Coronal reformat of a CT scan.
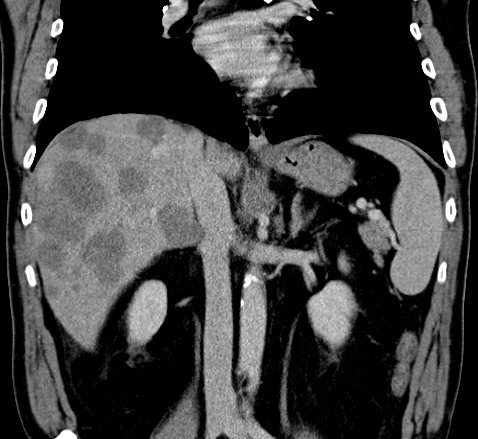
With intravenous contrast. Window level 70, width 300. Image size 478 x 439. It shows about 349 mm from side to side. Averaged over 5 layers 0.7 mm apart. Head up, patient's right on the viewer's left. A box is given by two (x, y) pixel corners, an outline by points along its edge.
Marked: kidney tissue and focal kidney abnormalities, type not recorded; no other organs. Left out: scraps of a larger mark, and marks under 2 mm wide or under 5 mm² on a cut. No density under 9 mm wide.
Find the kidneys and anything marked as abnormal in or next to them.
The right renal parenchyma is at (127, 279)-(169, 347). Left kidney tissue: in two parts, outline (336, 281) (344, 285) (350, 291) (354, 301) (354, 310) (350, 318) (350, 328) (348, 336) (345, 341) (337, 348) (332, 347) (325, 340) (316, 334) (313, 329) (308, 311) (308, 304) (312, 296) (322, 290) (327, 284) and (336, 254)-(350, 273).
No abnormality is recorded in either kidney on this cut.